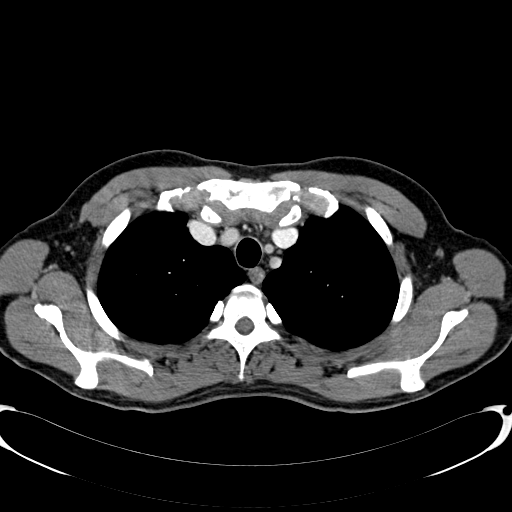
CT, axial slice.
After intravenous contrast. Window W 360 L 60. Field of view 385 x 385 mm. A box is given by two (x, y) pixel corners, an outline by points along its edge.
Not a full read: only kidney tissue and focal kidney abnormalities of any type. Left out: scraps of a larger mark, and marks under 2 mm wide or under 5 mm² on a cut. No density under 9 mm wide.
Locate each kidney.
This slice is roughly 27 cm above the level of the kidneys and shows no kidney.
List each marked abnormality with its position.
None.